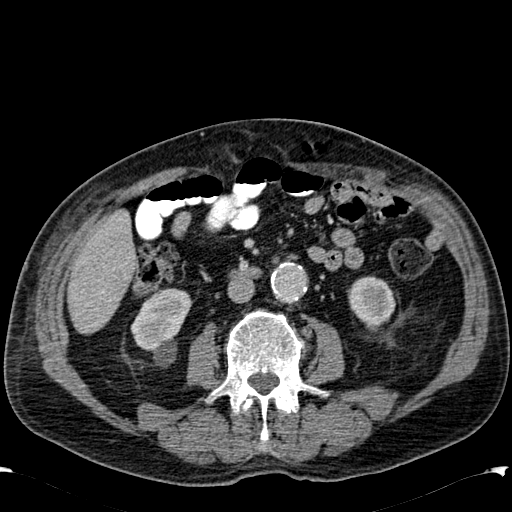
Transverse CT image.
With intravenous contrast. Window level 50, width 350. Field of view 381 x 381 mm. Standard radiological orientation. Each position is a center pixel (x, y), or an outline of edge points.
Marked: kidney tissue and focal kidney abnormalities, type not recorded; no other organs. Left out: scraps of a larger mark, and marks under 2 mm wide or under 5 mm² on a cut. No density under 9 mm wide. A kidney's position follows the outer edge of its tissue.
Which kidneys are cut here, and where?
Right kidney tissue: outline (164, 289) (175, 289) (186, 292) (190, 296) (191, 307) (184, 319) (184, 322) (179, 332) (172, 339) (173, 341) (168, 340) (163, 342) (154, 351) (144, 351) (134, 341) (132, 325) (146, 301) (159, 292) (164, 291); the slice crosses its lower pole. Left kidney tissue: outline (365, 278) (378, 278) (385, 281) (389, 286) (394, 297) (394, 313) (390, 319) (386, 321) (380, 329) (377, 330) (371, 329) (359, 319) (358, 315) (353, 310) (350, 303) (349, 291) (357, 281), at the level of its lower pole.
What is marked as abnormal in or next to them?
The right kidney has an abnormality of 23 x 17 mm, posterior part, at center (164, 354); about 20 HU inside, close to water in density, hypodense to the adjacent parenchyma (105 HU).
No abnormality is recorded in the left kidney on this cut.